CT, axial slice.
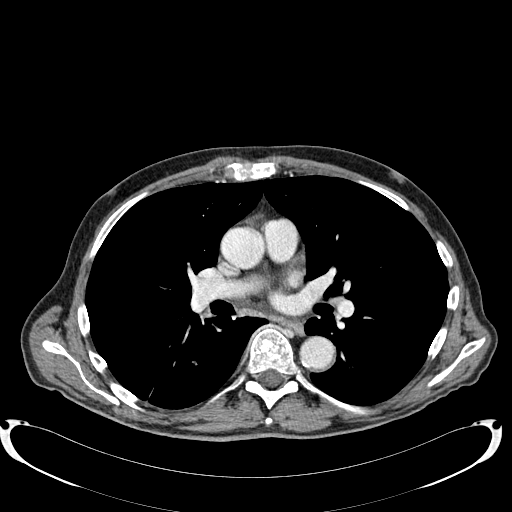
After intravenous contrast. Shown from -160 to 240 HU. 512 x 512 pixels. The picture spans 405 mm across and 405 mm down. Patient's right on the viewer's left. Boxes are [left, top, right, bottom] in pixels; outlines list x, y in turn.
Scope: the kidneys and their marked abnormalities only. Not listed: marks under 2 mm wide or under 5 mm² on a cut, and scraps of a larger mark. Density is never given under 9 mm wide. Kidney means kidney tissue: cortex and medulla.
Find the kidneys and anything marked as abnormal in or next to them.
This slice is about 16 cm above the level of the kidney and shows no kidney.